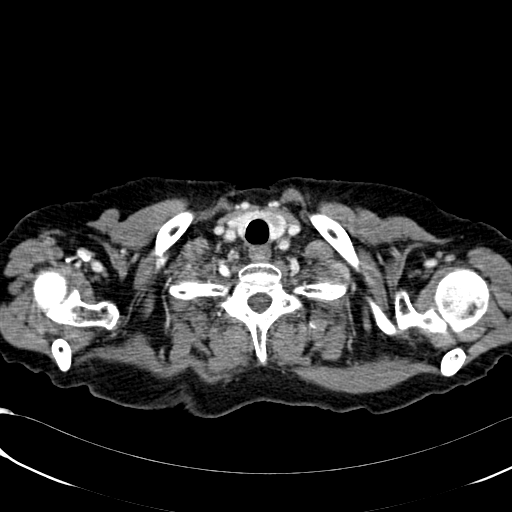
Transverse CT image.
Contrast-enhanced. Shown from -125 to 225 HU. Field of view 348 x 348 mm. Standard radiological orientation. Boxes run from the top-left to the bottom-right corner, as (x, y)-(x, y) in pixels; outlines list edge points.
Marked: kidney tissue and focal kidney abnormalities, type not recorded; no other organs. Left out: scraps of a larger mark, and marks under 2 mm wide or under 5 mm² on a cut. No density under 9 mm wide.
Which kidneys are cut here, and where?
This slice is roughly 26 cm above the level of the kidneys and shows no kidney.
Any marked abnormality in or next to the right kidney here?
No.
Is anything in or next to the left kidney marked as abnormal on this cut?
No.